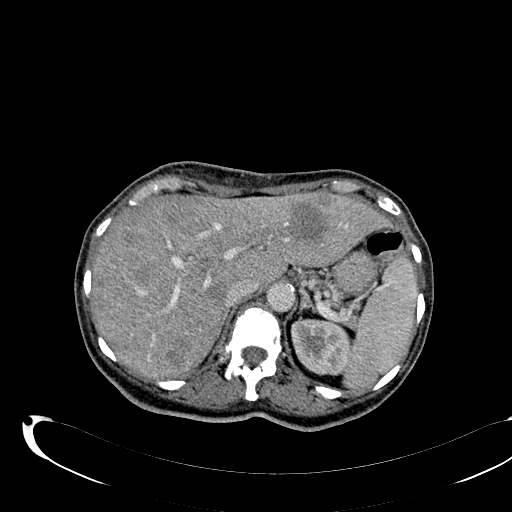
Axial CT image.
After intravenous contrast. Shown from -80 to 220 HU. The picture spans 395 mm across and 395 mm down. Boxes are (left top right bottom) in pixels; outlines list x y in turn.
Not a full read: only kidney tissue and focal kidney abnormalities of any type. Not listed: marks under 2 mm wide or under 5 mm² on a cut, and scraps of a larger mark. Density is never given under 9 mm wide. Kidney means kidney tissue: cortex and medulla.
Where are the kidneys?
No right kidney on this image. The left renal parenchyma is at (290 319 351 376); the slice crosses its upper third.
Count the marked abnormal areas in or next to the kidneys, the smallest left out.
None.
No focal abnormality is recorded in the left kidney on this cut.